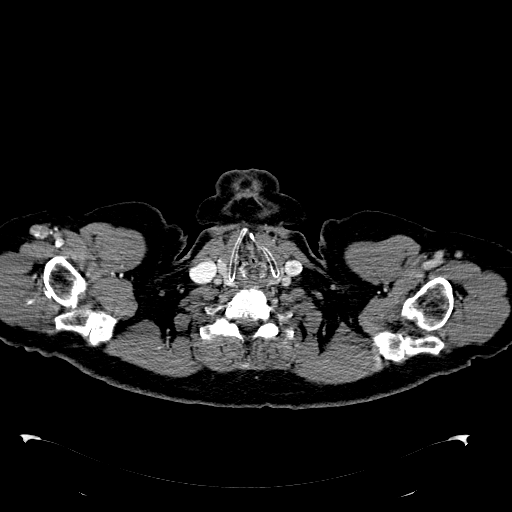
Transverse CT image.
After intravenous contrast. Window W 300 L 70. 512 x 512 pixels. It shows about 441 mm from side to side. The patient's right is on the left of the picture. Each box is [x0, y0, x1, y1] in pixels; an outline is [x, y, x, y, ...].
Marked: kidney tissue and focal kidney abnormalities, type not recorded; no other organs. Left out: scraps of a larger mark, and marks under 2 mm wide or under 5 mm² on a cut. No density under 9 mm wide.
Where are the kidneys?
This slice is about 26 cm above the level of the kidneys and shows no kidney.
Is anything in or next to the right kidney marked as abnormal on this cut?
No.
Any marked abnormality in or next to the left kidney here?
No.